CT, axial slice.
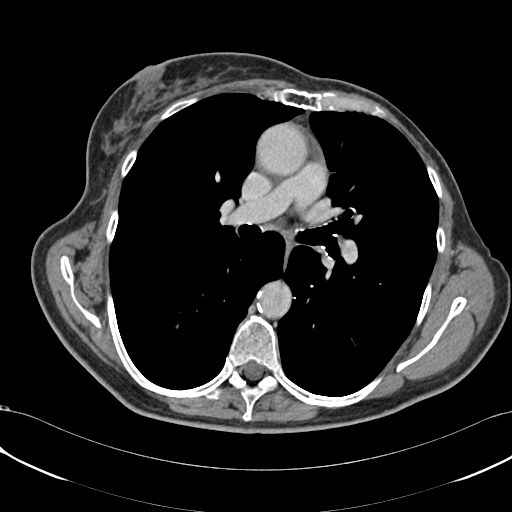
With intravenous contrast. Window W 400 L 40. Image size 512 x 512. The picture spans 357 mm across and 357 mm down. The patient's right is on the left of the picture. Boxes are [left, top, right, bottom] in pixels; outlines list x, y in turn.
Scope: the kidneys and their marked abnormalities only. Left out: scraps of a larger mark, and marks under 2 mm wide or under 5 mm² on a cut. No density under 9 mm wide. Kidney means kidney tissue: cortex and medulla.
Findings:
No kidney is on this slice, which lies about 17 cm above the level of the kidneys.